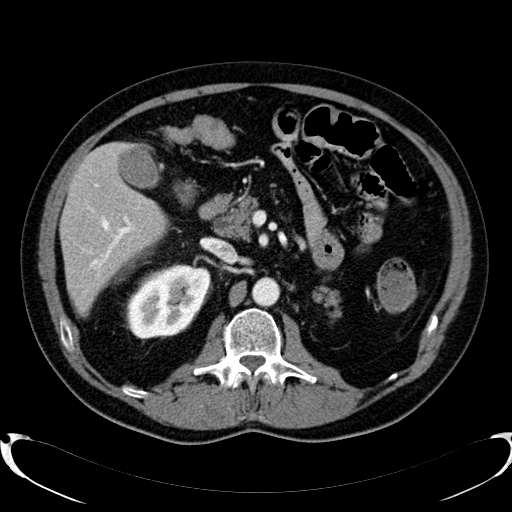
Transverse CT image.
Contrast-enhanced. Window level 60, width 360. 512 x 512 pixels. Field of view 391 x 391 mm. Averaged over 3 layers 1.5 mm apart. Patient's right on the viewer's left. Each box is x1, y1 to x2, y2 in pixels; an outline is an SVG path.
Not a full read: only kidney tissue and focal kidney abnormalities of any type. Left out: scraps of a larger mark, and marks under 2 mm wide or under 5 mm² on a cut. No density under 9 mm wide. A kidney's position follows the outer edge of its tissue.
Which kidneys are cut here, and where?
The right renal parenchyma is at x1=126 y1=264 x2=212 y2=341, at the level of its upper pole. The left kidney is not seen on this cut.
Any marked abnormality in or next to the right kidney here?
None to list on this cut.
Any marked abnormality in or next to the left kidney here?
No.